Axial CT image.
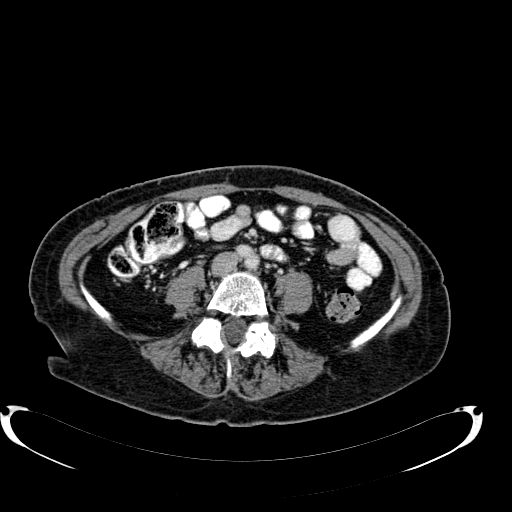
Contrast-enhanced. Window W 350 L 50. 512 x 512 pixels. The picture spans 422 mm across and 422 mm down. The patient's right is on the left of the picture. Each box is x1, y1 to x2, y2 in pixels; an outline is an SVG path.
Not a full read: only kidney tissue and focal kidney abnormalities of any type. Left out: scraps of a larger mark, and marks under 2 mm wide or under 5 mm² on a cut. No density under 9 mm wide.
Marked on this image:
This slice is roughly 3 cm below the level of the kidneys and shows no kidney.